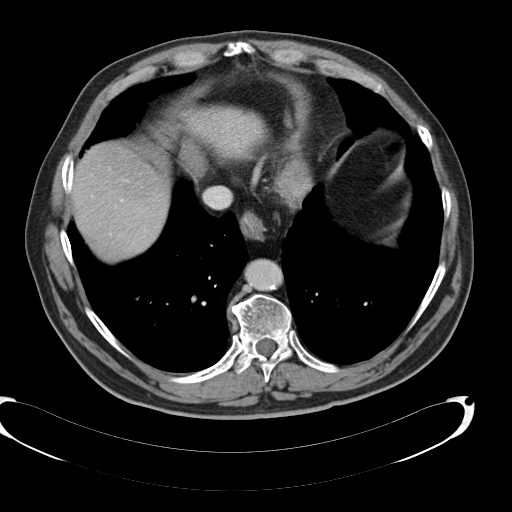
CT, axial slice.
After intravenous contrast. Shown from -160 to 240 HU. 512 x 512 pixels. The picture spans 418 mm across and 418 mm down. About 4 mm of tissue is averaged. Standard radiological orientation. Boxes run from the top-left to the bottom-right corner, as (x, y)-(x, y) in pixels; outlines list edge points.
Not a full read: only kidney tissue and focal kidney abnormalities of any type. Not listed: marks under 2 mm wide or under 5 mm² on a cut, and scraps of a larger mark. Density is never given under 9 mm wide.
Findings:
The slice lies above the level of the kidneys, by about 7 cm; no kidney tissue is cut.